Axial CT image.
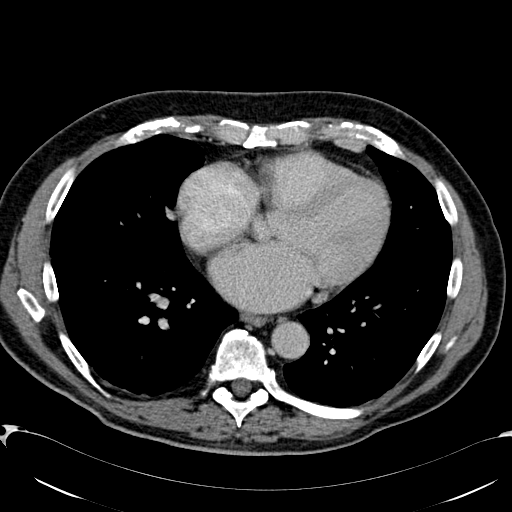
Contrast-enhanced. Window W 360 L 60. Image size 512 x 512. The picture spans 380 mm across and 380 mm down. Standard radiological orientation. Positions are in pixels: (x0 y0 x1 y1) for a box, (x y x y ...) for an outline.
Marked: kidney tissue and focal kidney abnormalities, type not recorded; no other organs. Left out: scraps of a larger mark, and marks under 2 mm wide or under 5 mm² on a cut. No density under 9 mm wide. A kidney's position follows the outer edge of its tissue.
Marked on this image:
This slice is about 11 cm above the level of the kidney and shows no kidney.